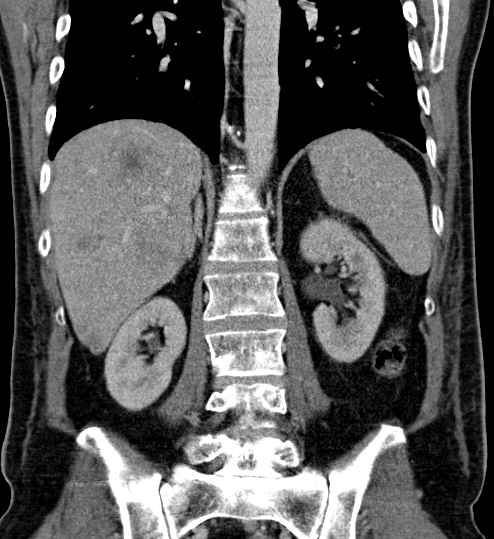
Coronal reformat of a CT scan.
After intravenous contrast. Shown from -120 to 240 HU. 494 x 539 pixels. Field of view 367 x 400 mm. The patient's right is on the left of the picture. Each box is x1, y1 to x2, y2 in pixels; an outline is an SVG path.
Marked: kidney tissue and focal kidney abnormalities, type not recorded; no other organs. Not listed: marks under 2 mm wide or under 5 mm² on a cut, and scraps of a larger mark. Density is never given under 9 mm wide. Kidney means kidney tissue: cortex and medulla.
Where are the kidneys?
Right kidney tissue: x1=103 y1=296 x2=188 y2=413. Left kidney x1=298 y1=216 x2=387 y2=365.
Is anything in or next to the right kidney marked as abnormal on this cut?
No. The right kidney shows no marked lesion here.
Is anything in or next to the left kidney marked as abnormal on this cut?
No. The left kidney shows no marked lesion here.